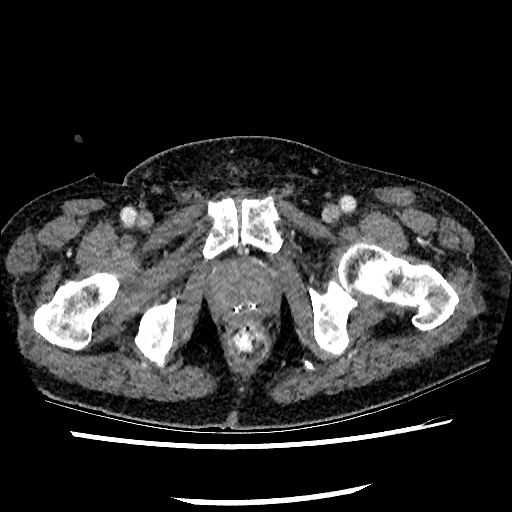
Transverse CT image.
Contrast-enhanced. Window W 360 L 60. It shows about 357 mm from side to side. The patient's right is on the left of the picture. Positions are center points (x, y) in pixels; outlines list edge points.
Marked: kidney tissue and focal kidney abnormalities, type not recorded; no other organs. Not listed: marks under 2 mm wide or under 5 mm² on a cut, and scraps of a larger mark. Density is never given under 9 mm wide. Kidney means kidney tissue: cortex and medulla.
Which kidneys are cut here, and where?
No kidney is on this slice, which lies about 13 cm below the level of the kidneys.
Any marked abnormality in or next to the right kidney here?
No.
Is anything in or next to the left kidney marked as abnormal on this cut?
No.